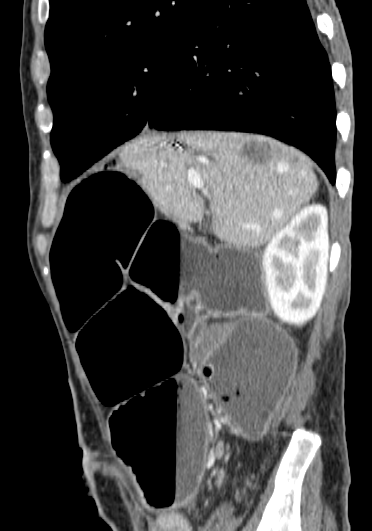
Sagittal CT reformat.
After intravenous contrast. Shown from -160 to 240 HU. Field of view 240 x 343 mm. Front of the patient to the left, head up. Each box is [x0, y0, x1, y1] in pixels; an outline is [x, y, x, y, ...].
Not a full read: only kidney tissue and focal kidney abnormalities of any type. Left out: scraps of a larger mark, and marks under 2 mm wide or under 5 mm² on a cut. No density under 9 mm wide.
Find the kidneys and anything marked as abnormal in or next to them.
Right kidney tissue: outline [310, 204, 319, 204, 324, 207, 327, 214, 329, 253, 327, 261, 325, 290, 318, 309, 308, 320, 301, 323, 289, 323, 282, 320, 274, 309, 271, 302, 268, 292, 268, 279, 263, 258, 274, 238, 296, 214, 302, 211].
No abnormality is recorded in the right kidney on this cut.